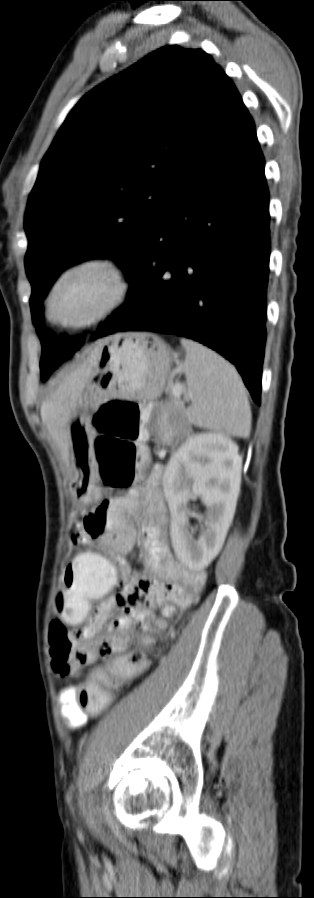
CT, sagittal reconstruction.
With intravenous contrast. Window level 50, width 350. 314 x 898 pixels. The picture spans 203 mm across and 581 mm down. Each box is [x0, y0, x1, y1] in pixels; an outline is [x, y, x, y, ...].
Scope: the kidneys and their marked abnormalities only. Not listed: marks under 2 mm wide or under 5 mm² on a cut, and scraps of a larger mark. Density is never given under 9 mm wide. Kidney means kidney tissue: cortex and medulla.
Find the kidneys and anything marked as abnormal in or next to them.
The left renal parenchyma is at [160, 431, 243, 573].
No focal lesion is recorded in the left kidney on this cut.